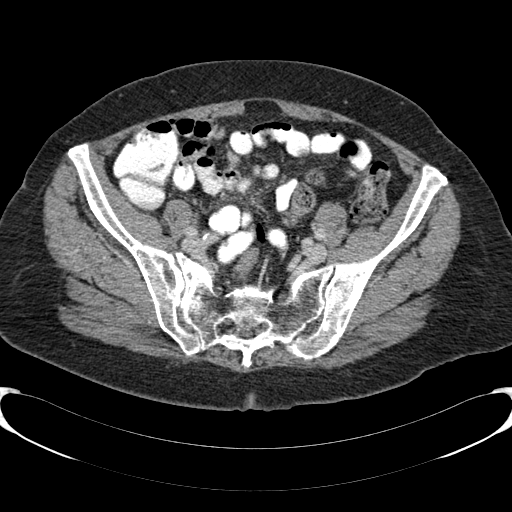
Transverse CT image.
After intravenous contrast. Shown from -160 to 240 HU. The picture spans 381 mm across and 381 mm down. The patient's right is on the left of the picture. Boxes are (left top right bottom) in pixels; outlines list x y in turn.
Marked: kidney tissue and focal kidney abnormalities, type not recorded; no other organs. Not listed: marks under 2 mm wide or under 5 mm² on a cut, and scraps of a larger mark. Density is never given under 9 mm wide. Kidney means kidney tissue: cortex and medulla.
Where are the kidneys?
No kidney is on this slice, which lies roughly 6 cm below the level of the kidneys.
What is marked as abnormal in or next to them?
None.